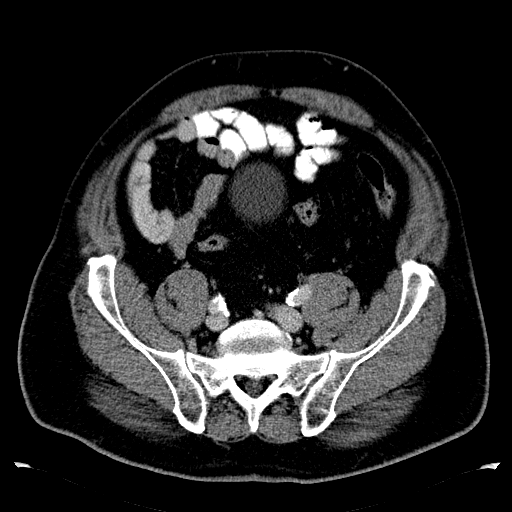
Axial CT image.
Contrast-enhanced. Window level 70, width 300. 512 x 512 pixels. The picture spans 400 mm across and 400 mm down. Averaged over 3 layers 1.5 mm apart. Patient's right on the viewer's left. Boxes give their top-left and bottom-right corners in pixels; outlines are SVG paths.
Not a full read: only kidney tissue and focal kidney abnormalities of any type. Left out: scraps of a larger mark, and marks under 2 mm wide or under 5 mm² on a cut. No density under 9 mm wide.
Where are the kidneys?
The slice lies below the level of the kidneys, by roughly 8 cm; no kidney tissue is cut.
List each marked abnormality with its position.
None.